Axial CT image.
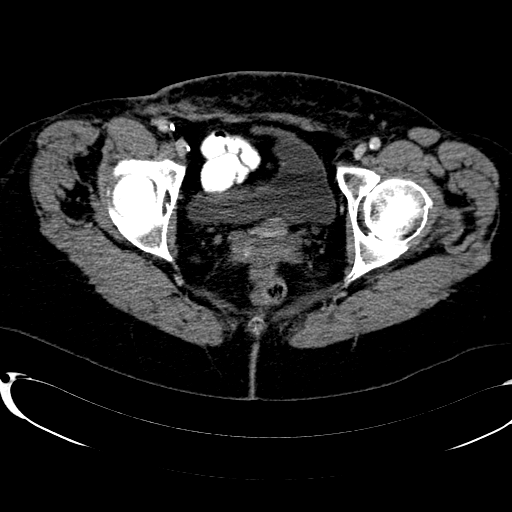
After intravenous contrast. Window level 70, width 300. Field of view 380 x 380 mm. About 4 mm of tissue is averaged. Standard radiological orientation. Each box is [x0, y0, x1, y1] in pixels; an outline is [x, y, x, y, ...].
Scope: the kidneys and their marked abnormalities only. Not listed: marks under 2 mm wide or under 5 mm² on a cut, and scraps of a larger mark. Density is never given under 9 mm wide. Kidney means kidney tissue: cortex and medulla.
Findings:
The slice lies below the level of the kidneys, by roughly 13 cm; no kidney tissue is cut.